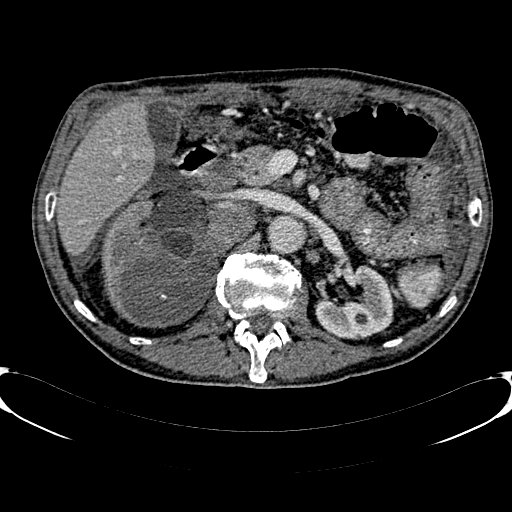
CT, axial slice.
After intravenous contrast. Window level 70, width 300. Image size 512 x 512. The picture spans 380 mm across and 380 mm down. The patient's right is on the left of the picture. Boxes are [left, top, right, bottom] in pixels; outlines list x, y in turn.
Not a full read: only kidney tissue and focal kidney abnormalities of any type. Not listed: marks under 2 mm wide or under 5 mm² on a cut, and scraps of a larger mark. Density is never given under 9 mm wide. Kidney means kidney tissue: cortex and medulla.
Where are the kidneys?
Right kidney tissue: in two parts, outline [144, 193, 148, 193, 149, 198, 153, 200, 150, 216, 140, 223, 138, 229, 125, 228, 117, 234, 114, 239, 113, 257, 111, 261, 112, 283, 123, 309, 134, 321, 132, 322, 127, 320, 113, 305, 107, 291, 106, 285, 106, 284, 104, 286, 101, 251, 105, 234, 108, 231, 109, 226, 125, 207, 136, 201] and [186, 229, 210, 254]. The left renal parenchyma is at [313, 265, 395, 342], cut through its interpolar region.
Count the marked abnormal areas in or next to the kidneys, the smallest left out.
One.
Abnormality of the right kidney, 85 x 82 mm, outline [124, 228, 136, 228, 156, 236, 182, 257, 190, 255, 198, 243, 203, 240, 209, 240, 218, 244, 218, 270, 211, 285, 208, 298, 205, 304, 198, 311, 177, 324, 165, 327, 143, 325, 134, 321, 125, 313, 111, 280, 111, 260, 113, 256, 114, 238, 117, 233]; average density 35 HU, hypodense to the adjacent parenchyma (70 HU).